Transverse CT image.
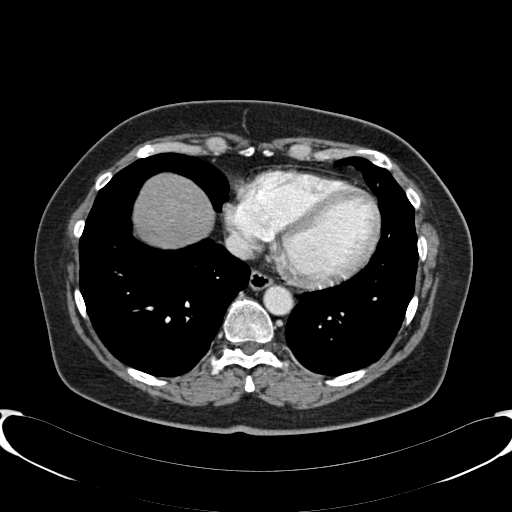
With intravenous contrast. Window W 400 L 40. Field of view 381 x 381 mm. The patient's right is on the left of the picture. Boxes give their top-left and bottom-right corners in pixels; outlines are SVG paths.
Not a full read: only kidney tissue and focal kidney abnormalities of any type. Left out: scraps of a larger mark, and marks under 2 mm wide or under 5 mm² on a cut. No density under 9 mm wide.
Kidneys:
No kidney is on this slice, which lies about 8 cm above the level of the kidneys.